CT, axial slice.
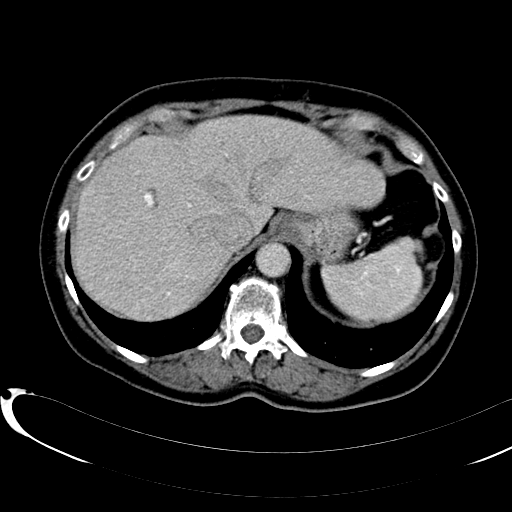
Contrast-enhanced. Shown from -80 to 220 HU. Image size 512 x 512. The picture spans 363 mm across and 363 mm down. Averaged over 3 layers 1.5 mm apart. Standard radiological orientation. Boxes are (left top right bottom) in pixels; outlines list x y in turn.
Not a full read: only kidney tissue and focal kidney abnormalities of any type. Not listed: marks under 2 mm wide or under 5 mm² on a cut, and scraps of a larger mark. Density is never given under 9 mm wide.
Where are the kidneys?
This slice is less than 3 cm above the level of the kidneys and shows no kidney.
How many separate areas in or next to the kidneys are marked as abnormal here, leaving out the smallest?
None.